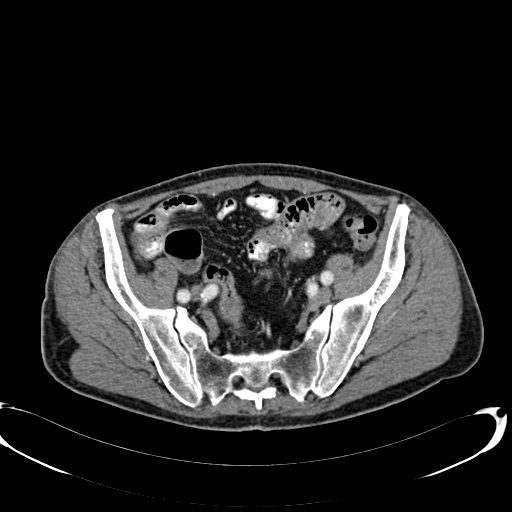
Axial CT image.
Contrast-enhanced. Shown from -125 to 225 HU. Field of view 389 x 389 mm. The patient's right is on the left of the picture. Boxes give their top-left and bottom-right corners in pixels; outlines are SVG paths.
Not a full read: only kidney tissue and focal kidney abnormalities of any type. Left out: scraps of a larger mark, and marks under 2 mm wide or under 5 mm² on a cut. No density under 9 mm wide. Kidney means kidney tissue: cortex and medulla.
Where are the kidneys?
The slice lies below the level of the kidney, by about 10 cm; no kidney tissue is cut.
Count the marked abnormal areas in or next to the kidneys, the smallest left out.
None.